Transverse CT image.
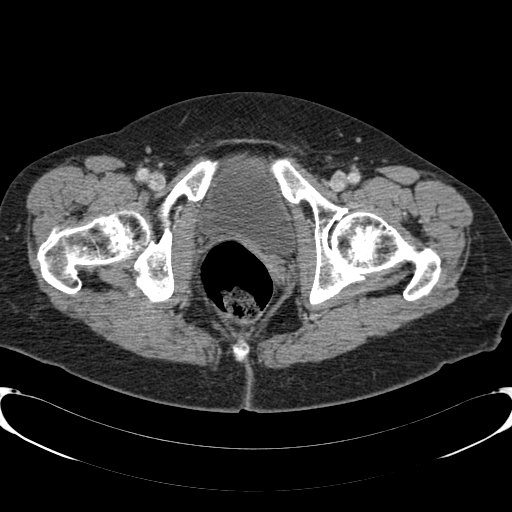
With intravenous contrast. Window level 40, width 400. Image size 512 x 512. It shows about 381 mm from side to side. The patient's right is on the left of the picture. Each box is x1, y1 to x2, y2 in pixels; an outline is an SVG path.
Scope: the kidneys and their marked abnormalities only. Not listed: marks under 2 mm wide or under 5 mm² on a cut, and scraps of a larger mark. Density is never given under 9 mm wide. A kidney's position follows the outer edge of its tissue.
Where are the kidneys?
This slice is about 15 cm below the level of the kidneys and shows no kidney.
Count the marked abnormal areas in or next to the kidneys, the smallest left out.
None.